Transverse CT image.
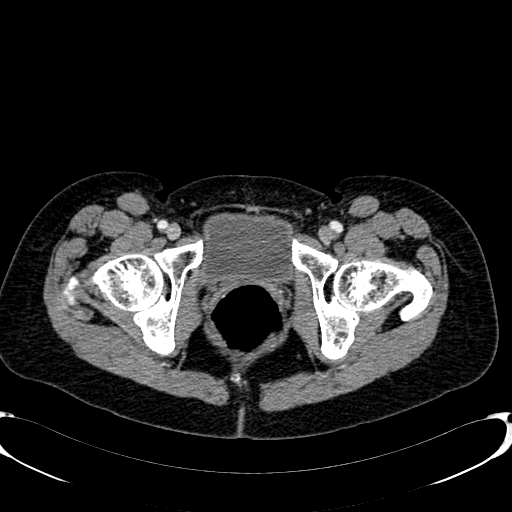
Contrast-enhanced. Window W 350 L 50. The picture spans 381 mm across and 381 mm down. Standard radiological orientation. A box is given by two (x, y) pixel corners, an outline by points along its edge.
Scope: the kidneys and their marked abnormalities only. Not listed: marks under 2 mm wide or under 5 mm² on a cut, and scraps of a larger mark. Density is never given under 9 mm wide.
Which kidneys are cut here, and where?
This slice is roughly 19 cm below the level of the kidneys and shows no kidney.
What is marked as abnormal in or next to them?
None.